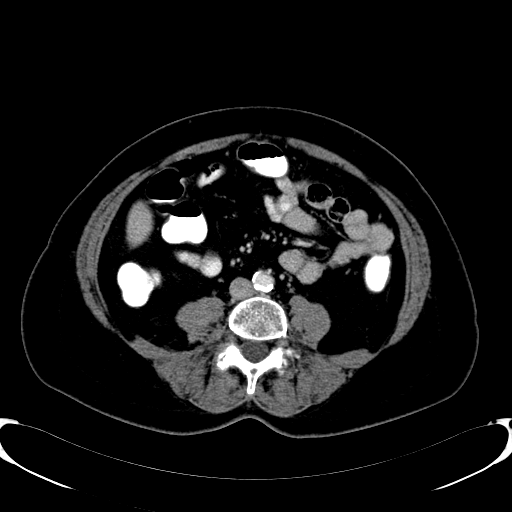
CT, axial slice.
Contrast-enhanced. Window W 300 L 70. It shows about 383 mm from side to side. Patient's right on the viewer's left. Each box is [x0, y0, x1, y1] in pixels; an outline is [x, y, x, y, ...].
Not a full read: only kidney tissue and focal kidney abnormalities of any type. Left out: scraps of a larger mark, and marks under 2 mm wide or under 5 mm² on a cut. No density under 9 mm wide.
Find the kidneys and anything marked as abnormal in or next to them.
No kidney is on this slice, which lies less than 3 cm below the level of the kidneys.